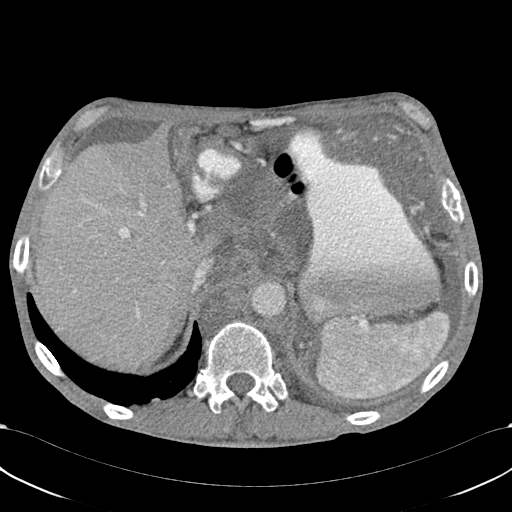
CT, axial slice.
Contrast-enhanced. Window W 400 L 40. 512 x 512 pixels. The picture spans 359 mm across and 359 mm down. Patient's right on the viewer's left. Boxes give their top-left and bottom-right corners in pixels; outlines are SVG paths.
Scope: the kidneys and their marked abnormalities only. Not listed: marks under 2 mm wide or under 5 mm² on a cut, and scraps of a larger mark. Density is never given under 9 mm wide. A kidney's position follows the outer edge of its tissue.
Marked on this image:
This slice is about 3 cm above the level of the kidney and shows no kidney.